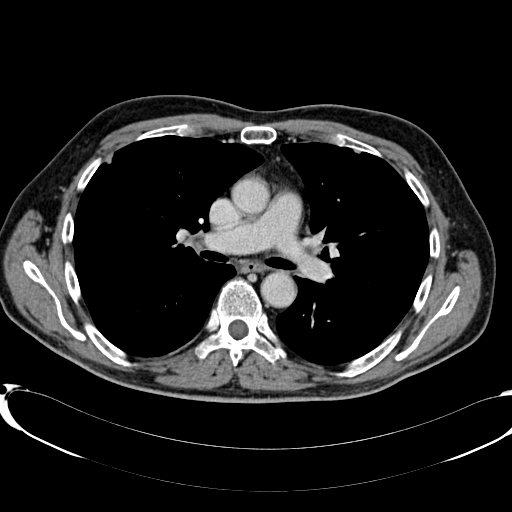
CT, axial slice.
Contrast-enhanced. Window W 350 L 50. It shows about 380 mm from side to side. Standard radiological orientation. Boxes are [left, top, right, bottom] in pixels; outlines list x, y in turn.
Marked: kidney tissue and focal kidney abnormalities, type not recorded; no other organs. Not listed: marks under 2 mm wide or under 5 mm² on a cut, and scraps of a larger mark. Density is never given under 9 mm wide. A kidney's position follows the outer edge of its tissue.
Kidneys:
No kidney is on this slice, which lies about 20 cm above the level of the kidney.